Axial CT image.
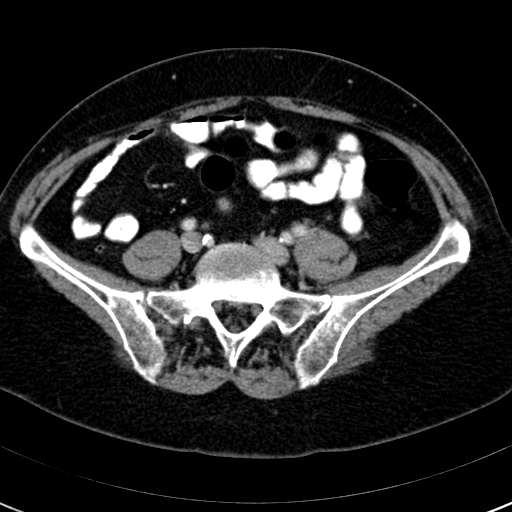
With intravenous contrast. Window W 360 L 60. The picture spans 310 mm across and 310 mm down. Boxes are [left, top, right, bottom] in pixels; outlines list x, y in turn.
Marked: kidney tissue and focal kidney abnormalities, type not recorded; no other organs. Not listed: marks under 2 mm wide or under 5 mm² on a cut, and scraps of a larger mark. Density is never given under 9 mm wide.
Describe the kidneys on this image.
The slice lies below the level of the kidneys, by roughly 9 cm; no kidney tissue is cut.